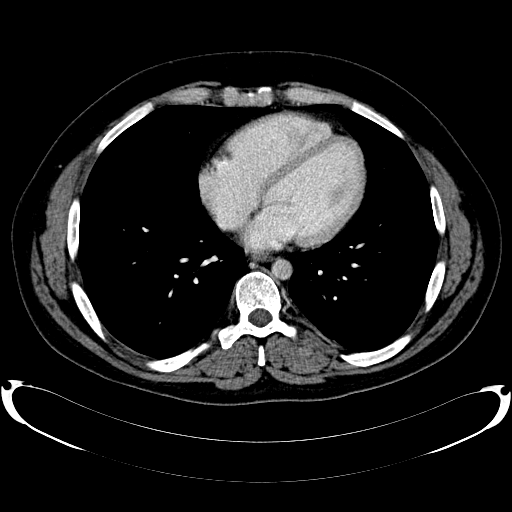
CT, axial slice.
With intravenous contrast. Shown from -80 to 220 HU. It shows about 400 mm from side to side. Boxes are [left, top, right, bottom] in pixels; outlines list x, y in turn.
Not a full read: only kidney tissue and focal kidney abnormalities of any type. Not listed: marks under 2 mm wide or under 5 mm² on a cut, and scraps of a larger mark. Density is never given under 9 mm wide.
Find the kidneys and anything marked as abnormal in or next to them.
This slice is about 11 cm above the level of the kidneys and shows no kidney.